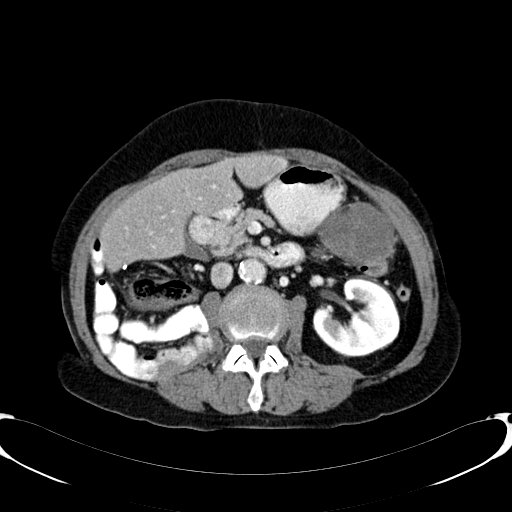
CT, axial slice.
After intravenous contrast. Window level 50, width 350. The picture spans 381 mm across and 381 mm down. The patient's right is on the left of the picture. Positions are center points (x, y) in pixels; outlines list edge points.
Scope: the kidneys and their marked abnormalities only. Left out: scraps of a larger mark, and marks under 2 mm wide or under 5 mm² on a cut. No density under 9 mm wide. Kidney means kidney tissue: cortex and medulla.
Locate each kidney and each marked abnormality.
There is no right kidney. Left kidney tissue: outline (349, 280) (371, 281) (386, 290) (390, 294) (392, 300) (394, 301) (396, 311) (398, 312) (399, 316) (400, 330) (396, 339) (386, 347) (381, 348) (378, 351) (369, 353) (368, 355) (348, 356) (344, 355) (343, 353) (337, 352) (335, 349) (333, 349) (330, 345) (328, 345) (321, 339) (316, 329) (314, 328) (314, 314) (318, 309) (327, 310) (332, 314) (332, 316) (336, 320) (342, 324) (348, 325) (349, 327) (352, 323) (353, 314) (359, 313) (361, 310) (366, 308) (367, 306) (365, 304) (359, 301) (349, 300) (347, 295) (345, 294) (345, 282); the slice crosses its middle third.
No focal abnormality is marked in the left kidney on this image.